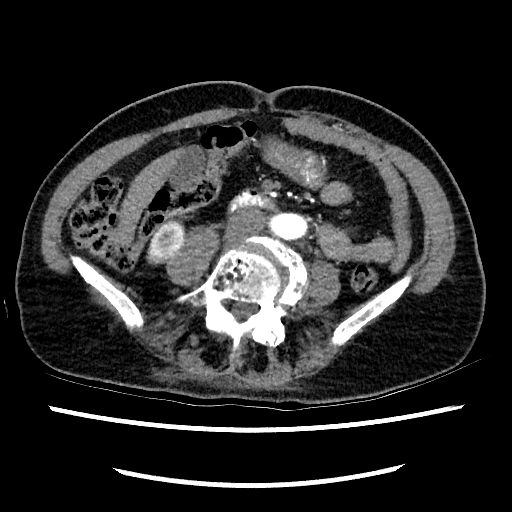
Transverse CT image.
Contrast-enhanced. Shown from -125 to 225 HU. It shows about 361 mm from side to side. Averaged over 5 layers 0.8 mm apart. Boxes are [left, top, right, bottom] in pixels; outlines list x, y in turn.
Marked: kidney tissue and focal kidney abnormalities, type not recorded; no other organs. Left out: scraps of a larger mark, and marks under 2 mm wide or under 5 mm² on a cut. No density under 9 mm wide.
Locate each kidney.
Right kidney tissue: outline [173, 222, 178, 222, 182, 226, 183, 231, 182, 234, 183, 238, 180, 247, 170, 258, 164, 261, 152, 261, 150, 258, 150, 249, 154, 236, 158, 230, 164, 225], cut through its lower third. The left kidney is not seen on this cut.
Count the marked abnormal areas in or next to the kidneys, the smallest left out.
None.
No focal abnormality is marked in the right kidney on this image.